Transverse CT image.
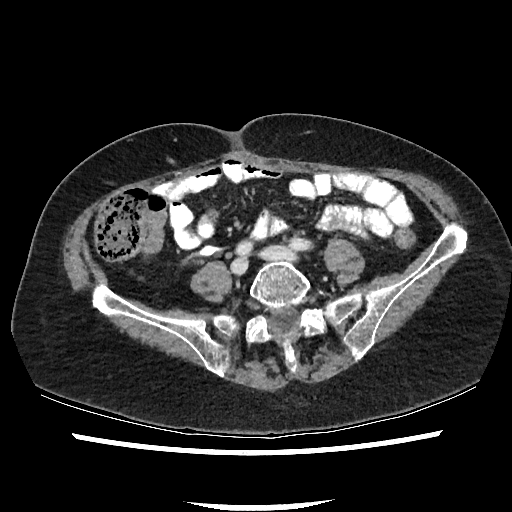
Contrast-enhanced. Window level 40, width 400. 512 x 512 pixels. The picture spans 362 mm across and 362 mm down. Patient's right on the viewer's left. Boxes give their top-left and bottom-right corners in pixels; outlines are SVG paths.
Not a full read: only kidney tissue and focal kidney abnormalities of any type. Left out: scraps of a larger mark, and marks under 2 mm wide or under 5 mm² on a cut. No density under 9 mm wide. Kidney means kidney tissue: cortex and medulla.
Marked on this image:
The slice lies below the level of the kidneys, by roughly 4 cm; no kidney tissue is cut.